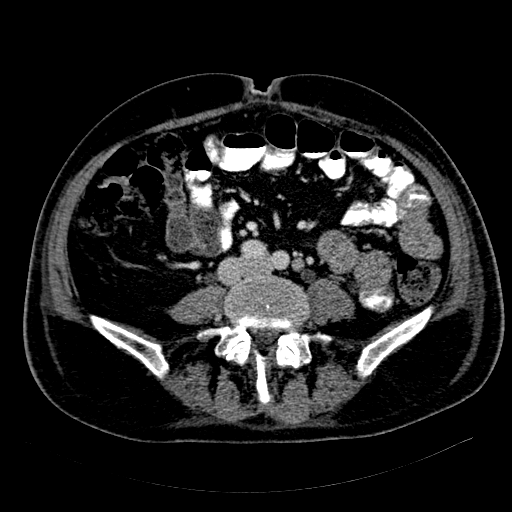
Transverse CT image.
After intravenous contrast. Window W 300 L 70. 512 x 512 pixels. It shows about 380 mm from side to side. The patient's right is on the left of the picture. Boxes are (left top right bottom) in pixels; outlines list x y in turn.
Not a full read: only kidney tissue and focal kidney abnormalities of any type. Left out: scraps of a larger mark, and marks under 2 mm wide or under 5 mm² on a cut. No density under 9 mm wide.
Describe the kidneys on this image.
The slice lies below the level of the kidneys, by less than 3 cm; no kidney tissue is cut.